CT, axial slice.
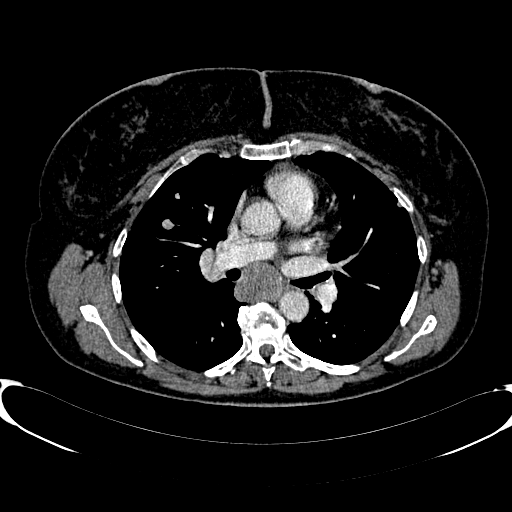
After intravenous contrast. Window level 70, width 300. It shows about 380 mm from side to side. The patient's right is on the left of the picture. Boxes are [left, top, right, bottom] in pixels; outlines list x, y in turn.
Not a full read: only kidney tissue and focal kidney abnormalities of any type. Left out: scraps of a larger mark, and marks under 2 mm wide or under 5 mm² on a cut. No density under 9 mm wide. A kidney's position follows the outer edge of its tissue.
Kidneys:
No kidney is on this slice, which lies roughly 11 cm above the level of the kidneys.